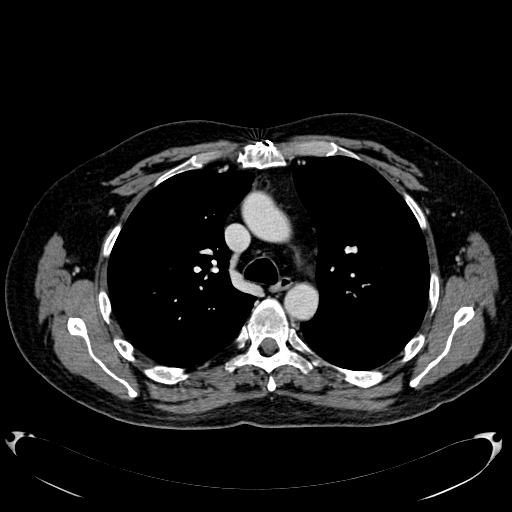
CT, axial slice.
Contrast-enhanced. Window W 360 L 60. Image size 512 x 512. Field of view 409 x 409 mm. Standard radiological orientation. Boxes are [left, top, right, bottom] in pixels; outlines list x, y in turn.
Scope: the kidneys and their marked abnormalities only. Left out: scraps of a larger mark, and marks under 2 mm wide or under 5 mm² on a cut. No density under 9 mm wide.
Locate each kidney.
No kidney is on this slice, which lies about 16 cm above the level of the kidneys.
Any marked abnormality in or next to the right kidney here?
No.
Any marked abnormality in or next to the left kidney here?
No.